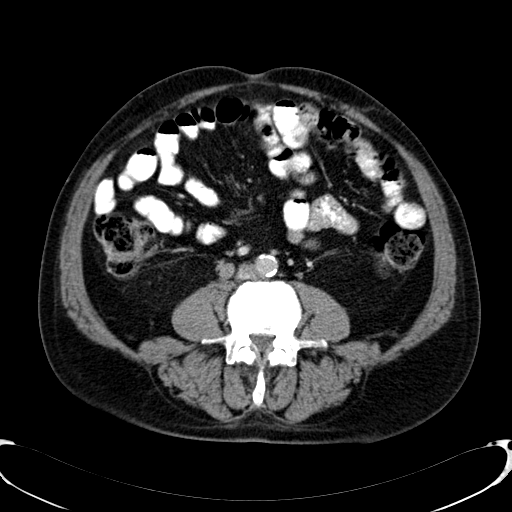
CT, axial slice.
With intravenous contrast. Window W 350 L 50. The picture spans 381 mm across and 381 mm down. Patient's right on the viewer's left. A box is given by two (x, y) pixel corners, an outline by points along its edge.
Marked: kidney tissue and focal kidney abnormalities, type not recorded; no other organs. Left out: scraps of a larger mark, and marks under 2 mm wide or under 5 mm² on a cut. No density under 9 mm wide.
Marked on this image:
The slice lies below the level of the kidneys, by less than 3 cm; no kidney tissue is cut.